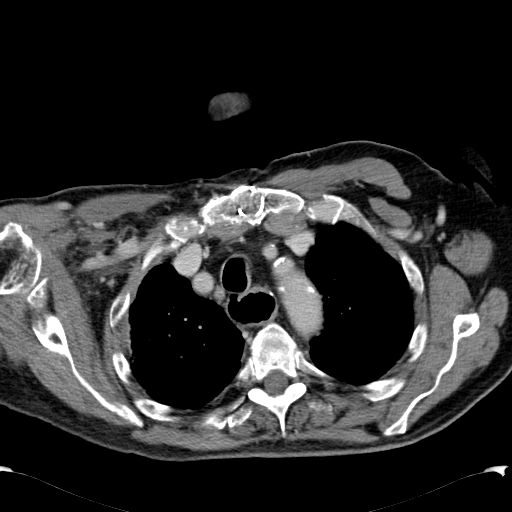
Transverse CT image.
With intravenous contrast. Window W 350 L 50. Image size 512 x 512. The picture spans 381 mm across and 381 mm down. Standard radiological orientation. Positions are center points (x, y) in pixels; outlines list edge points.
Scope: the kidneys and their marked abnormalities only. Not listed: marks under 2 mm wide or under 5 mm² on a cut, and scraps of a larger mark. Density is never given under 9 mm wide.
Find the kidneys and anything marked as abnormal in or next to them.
No kidney is on this slice, which lies roughly 21 cm above the level of the kidneys.